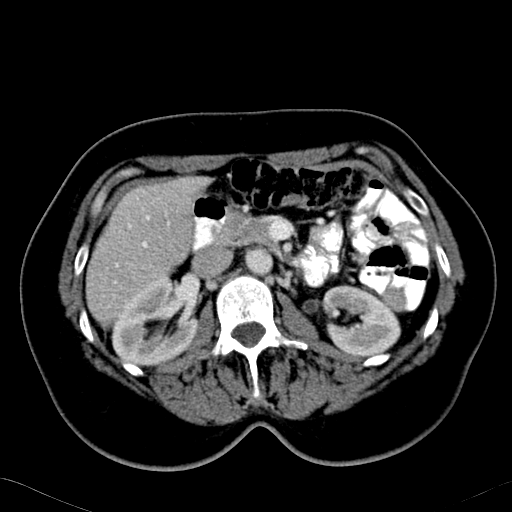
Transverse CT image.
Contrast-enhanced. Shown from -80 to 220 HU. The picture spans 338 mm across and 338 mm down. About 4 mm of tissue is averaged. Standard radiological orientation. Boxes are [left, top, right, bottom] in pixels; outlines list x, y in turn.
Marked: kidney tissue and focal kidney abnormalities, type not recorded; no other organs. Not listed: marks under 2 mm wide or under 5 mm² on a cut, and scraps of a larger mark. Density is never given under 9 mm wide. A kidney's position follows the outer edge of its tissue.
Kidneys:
Right kidney tissue: outline [164, 277, 168, 277, 171, 280, 172, 284, 171, 297, 168, 301, 168, 317, 166, 304, 159, 310, 150, 312, 147, 315, 146, 321, 144, 323, 144, 325, 147, 329, 144, 338, 150, 339, 157, 335, 168, 335, 169, 337, 171, 337, 182, 324, 186, 321, 190, 321, 193, 319, 197, 320, 199, 325, 197, 333, 189, 347, 185, 351, 170, 360, 153, 366, 142, 366, 135, 363, 130, 363, 121, 358, 113, 348, 112, 335, 114, 327, 117, 324, 122, 312, 134, 295, 148, 285, 159, 280, 160, 281]. Left kidney tissue: outline [344, 285, 357, 287, 358, 289, 366, 291, 373, 296, 376, 296, 391, 309, 397, 318, 401, 327, 400, 338, 393, 346, 386, 351, 369, 357, 350, 355, 343, 351, 332, 340, 329, 333, 329, 325, 331, 324, 341, 326, 346, 329, 353, 329, 356, 327, 361, 328, 363, 325, 361, 317, 362, 315, 360, 313, 355, 314, 349, 308, 345, 307, 336, 307, 329, 312, 325, 307, 324, 298, 328, 290, 334, 287].
No focal lesion is recorded in either kidney on this cut.